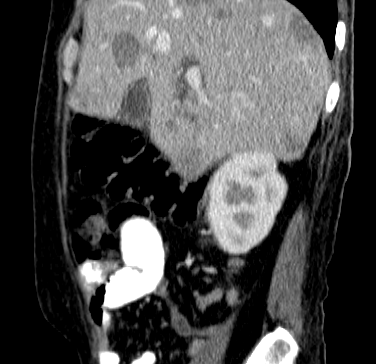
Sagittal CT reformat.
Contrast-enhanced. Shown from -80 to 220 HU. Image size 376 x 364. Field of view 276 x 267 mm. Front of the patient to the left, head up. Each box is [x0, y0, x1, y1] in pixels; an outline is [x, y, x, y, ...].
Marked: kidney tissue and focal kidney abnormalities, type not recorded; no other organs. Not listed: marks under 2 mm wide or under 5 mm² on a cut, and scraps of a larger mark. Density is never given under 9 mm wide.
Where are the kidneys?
Right kidney tissue: [206, 151, 288, 256].
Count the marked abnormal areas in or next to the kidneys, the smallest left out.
None.
No focal lesion is recorded in the right kidney on this cut.